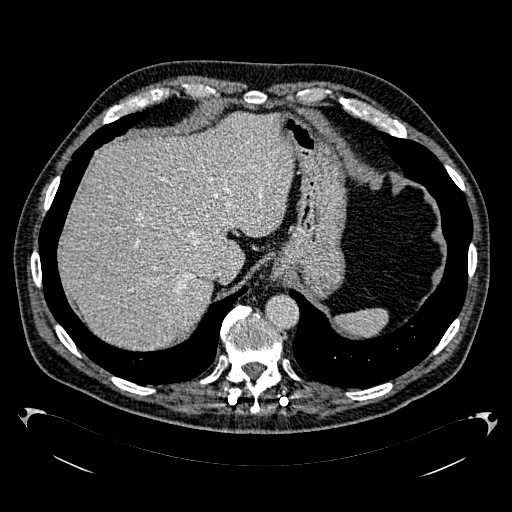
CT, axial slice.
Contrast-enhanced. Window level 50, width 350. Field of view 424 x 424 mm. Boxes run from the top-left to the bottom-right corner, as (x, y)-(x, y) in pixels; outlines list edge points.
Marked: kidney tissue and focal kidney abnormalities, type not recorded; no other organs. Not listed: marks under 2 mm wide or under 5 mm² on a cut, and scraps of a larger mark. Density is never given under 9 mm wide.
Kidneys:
No kidney is on this slice, which lies about 4 cm above the level of the kidney.